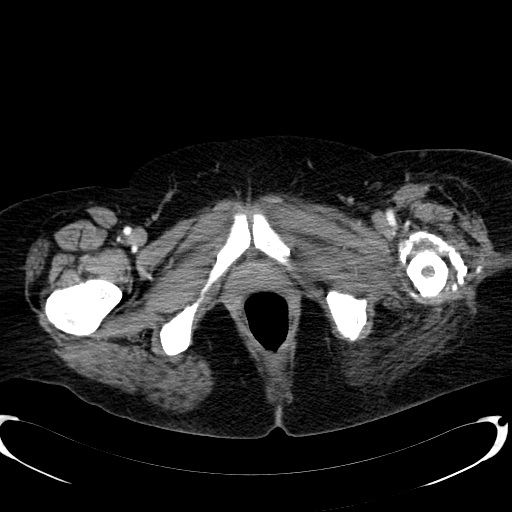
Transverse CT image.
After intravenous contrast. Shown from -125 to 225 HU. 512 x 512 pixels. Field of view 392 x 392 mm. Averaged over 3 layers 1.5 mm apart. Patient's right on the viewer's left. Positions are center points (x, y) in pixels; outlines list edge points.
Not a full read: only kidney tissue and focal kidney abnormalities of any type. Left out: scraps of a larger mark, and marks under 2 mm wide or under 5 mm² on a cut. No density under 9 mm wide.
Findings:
The slice lies below the level of the kidneys, by roughly 23 cm; no kidney tissue is cut.